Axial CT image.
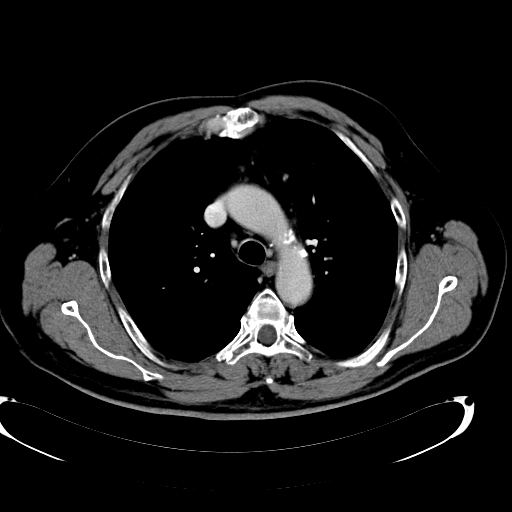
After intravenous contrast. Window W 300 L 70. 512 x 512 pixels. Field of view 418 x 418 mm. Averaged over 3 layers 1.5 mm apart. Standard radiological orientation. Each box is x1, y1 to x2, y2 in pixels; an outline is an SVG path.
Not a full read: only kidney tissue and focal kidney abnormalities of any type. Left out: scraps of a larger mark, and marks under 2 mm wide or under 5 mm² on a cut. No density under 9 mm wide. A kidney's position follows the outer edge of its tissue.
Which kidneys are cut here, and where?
No kidney is on this slice, which lies about 20 cm above the level of the kidneys.
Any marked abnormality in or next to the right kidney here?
No.
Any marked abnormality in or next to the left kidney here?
No.